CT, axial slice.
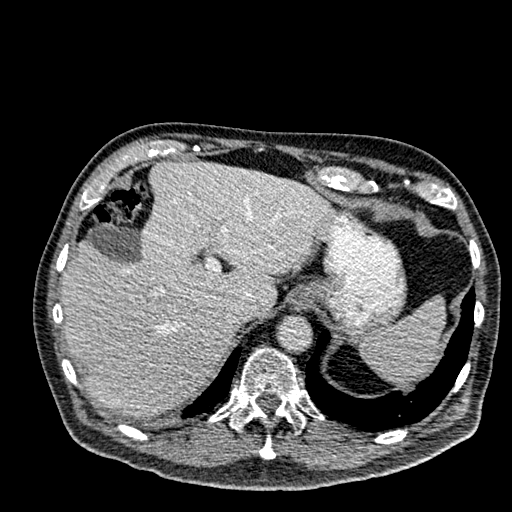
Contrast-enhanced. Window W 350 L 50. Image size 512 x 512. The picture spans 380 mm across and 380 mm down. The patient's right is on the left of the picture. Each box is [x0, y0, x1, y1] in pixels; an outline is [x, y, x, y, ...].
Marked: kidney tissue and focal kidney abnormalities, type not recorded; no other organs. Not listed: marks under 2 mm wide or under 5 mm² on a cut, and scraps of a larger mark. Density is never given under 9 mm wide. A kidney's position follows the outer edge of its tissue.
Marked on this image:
The slice lies above the level of the kidney, by roughly 3 cm; no kidney tissue is cut.